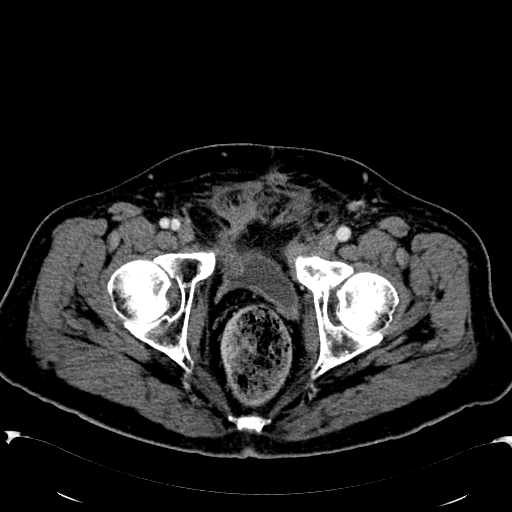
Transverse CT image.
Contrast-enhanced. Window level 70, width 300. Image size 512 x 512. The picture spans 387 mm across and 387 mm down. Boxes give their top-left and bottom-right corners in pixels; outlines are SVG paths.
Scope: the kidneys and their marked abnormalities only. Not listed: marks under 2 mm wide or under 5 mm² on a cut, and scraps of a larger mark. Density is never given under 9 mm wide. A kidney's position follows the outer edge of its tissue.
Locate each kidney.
This slice is about 18 cm below the level of the kidneys and shows no kidney.
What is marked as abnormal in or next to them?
None.